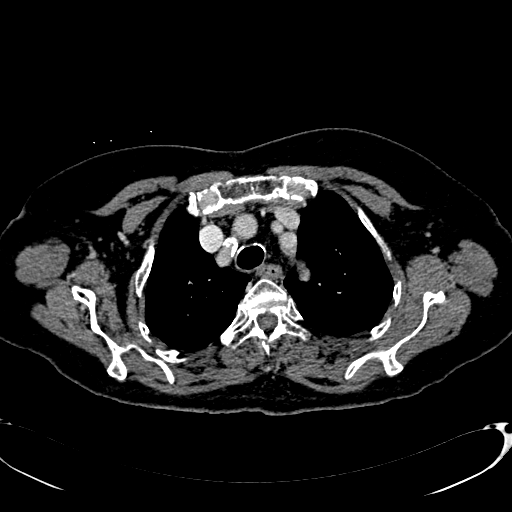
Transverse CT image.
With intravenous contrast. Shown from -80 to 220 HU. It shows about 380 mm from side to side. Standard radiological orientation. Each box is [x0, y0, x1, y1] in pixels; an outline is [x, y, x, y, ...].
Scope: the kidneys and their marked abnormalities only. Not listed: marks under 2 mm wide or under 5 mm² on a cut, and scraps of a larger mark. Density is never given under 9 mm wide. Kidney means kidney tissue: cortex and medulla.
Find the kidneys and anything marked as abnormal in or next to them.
No kidney is on this slice, which lies roughly 22 cm above the level of the kidneys.